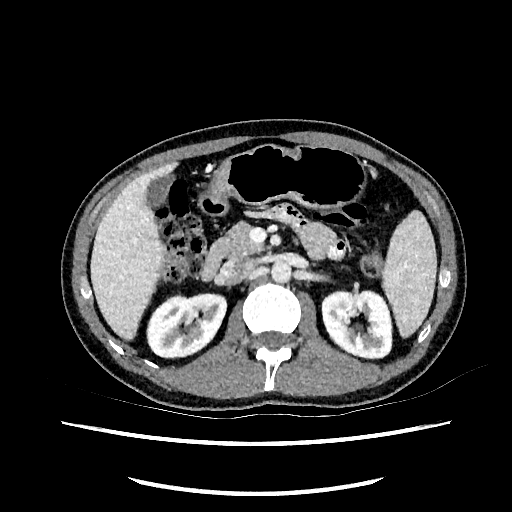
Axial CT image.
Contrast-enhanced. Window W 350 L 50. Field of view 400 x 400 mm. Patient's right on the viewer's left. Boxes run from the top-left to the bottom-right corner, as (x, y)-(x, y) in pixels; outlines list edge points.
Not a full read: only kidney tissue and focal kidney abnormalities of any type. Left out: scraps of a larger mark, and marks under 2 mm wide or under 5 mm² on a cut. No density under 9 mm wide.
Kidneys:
The right renal parenchyma is at (147, 292)-(229, 360). Left kidney tissue: (320, 289)-(394, 361).
No abnormality is recorded in either kidney on this cut.